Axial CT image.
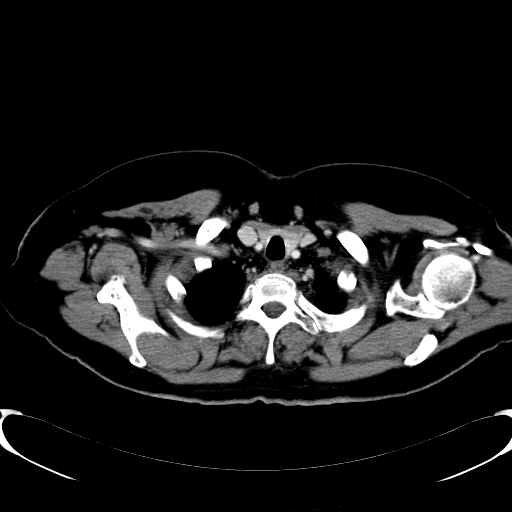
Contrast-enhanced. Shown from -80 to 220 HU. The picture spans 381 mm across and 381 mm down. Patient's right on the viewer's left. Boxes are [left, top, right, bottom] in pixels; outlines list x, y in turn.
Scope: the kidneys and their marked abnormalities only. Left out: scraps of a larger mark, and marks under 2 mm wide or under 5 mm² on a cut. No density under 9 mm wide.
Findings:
This slice is roughly 27 cm above the level of the kidneys and shows no kidney.